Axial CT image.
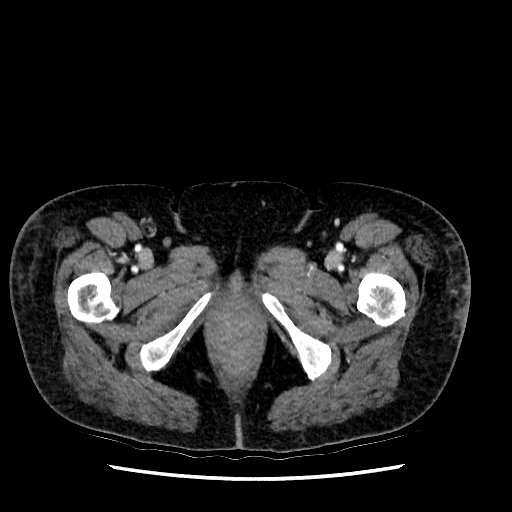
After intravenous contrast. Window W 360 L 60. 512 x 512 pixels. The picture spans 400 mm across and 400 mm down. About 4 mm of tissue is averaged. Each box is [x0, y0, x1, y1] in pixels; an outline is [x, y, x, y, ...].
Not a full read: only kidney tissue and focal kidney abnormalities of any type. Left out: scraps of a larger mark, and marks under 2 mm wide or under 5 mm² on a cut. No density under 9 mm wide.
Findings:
The slice lies below the level of the kidneys, by roughly 18 cm; no kidney tissue is cut.